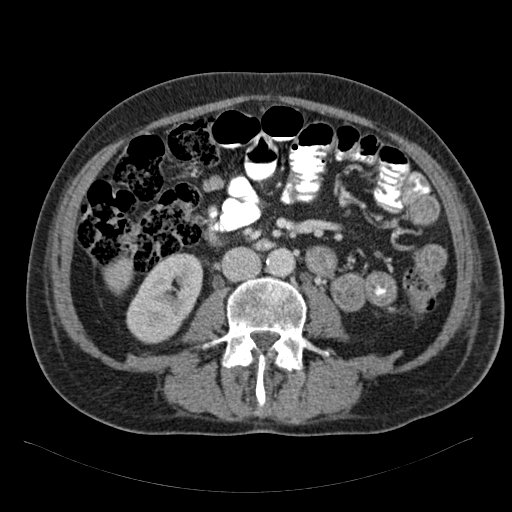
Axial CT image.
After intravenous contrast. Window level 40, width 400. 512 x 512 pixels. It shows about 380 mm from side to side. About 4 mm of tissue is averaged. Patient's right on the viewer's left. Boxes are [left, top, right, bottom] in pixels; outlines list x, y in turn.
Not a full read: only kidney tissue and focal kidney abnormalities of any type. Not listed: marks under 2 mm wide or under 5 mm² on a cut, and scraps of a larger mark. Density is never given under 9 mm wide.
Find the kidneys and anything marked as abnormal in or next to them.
The right renal parenchyma is at [126, 252, 204, 344], at the level of its lower pole. The left kidney is not seen on this cut.